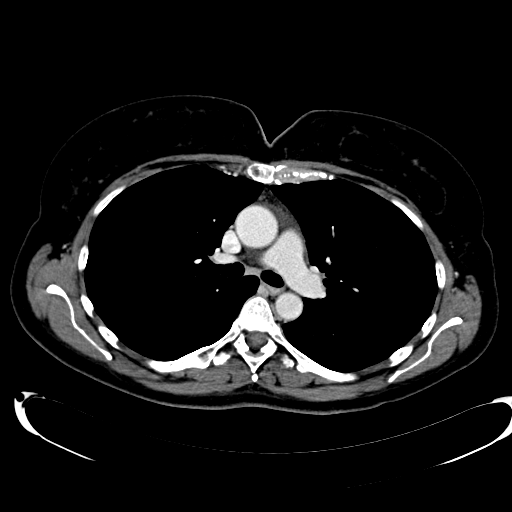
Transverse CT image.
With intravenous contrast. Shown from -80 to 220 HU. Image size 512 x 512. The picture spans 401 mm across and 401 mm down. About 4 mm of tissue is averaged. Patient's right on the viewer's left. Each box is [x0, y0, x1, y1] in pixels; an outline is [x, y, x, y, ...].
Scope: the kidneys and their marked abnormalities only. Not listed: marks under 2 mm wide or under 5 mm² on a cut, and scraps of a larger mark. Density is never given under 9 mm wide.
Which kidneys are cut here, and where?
The slice lies above the level of the kidneys, by roughly 17 cm; no kidney tissue is cut.
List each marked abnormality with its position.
None.